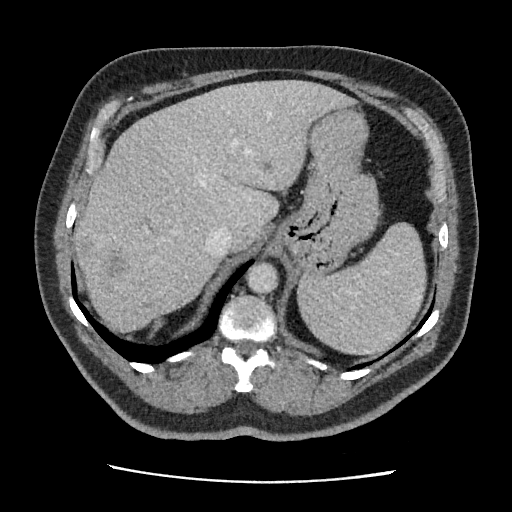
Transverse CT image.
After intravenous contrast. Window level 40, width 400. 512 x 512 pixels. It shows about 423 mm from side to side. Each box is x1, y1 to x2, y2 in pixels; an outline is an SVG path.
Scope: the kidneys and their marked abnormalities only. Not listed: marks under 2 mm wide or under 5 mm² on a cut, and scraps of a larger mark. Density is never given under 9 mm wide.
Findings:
This slice is less than 3 cm above the level of the kidneys and shows no kidney.